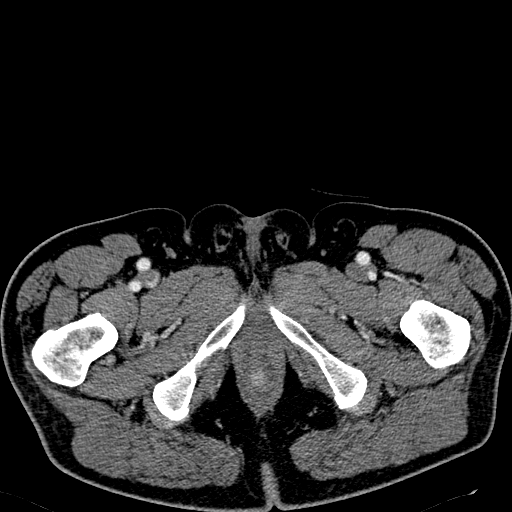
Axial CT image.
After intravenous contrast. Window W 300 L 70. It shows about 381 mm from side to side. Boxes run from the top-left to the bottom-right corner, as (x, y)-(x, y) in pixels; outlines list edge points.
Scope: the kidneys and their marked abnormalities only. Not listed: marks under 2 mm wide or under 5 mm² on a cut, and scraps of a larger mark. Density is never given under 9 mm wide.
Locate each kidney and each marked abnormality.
The slice lies below the level of the kidneys, by roughly 25 cm; no kidney tissue is cut.